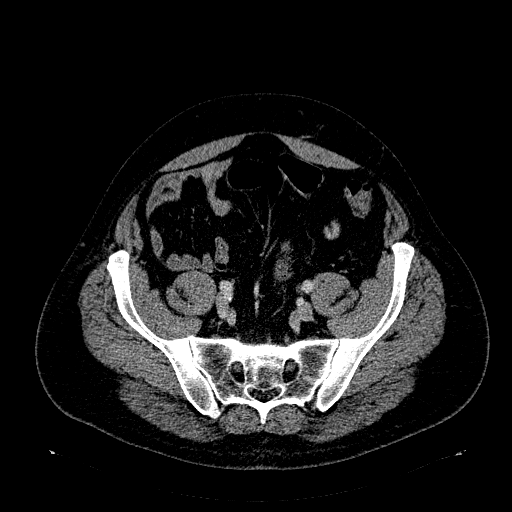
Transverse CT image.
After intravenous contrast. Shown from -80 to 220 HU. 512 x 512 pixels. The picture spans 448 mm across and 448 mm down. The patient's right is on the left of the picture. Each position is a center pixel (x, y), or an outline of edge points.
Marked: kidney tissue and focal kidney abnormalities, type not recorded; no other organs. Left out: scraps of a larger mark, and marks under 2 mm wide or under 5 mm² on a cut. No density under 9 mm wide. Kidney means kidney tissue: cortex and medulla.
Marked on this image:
This slice is about 11 cm below the level of the kidneys and shows no kidney.